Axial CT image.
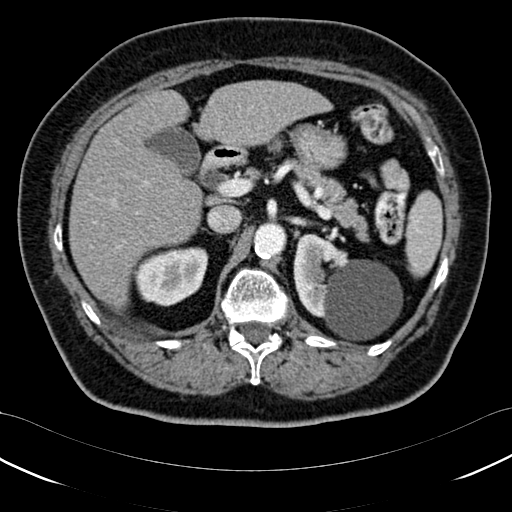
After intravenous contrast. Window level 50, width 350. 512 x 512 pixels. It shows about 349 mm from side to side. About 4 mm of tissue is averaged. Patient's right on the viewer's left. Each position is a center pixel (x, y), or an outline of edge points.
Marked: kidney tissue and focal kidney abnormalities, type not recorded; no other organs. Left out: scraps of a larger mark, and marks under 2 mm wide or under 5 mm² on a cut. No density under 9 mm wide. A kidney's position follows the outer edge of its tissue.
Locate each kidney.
Right kidney tissue: outline (191, 248) (204, 249) (205, 253) (207, 254) (207, 270) (205, 271) (204, 279) (202, 281) (200, 288) (196, 290) (192, 295) (187, 296) (182, 301) (176, 302) (173, 305) (160, 305) (156, 302) (145, 301) (142, 298) (141, 294) (139, 293) (138, 284) (136, 283) (136, 273) (138, 272) (138, 268) (141, 266) (141, 264) (148, 258) (155, 257) (156, 255) (165, 254) (166, 252) (170, 251) (181, 251) (182, 249), cut through its upper pole. Left kidney tissue: outline (305, 235) (315, 235) (330, 242) (335, 247) (337, 253) (335, 255) (336, 256) (338, 254) (347, 254) (345, 256) (348, 257) (350, 260) (349, 263) (339, 268) (337, 265) (332, 265) (337, 263) (333, 263) (338, 260) (334, 259) (324, 259) (320, 261) (322, 263) (317, 264) (321, 265) (321, 269) (324, 273) (323, 276) (327, 280) (330, 280) (330, 284) (324, 297) (324, 308) (326, 314) (326, 319) (323, 320) (319, 316) (314, 316) (304, 306) (298, 294) (294, 281) (294, 258) (297, 249) (297, 243) (301, 237).
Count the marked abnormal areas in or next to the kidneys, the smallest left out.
One.
57 x 52 mm lesion of the left kidney, outline (359, 260) (369, 260) (385, 265) (397, 278) (401, 287) (402, 294) (402, 306) (400, 314) (389, 327) (379, 335) (363, 341) (346, 339) (332, 331) (327, 324) (324, 309) (324, 296) (333, 275) (340, 267) (346, 263); attenuation near 5 HU, near water density, darker than the nearby kidney tissue (about 95 HU).
The right kidney shows no marked lesion here.